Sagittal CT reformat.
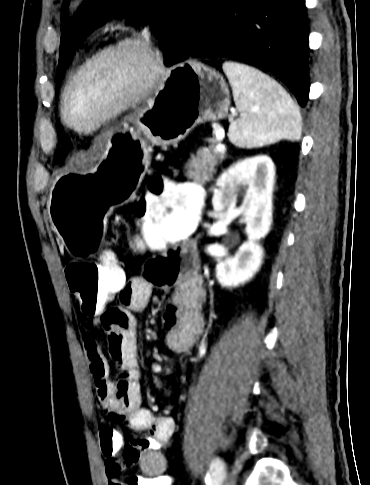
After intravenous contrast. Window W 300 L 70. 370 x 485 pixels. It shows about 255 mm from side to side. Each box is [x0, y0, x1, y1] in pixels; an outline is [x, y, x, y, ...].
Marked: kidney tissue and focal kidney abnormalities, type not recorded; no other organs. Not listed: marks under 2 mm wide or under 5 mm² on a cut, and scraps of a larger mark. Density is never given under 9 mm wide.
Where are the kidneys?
Left kidney [210, 152, 277, 290].
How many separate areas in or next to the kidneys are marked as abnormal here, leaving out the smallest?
One.
Lesion of the left kidney, anterior upper pole, 6 x 2 mm, at [212, 184, 223, 191].